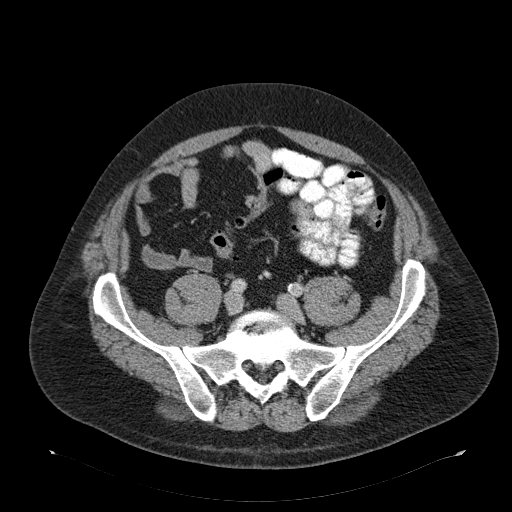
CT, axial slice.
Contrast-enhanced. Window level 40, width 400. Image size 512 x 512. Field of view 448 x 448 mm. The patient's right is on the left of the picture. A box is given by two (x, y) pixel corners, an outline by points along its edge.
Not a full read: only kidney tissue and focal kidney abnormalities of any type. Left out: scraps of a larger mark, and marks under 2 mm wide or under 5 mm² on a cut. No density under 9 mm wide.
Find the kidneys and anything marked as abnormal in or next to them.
This slice is roughly 9 cm below the level of the kidneys and shows no kidney.